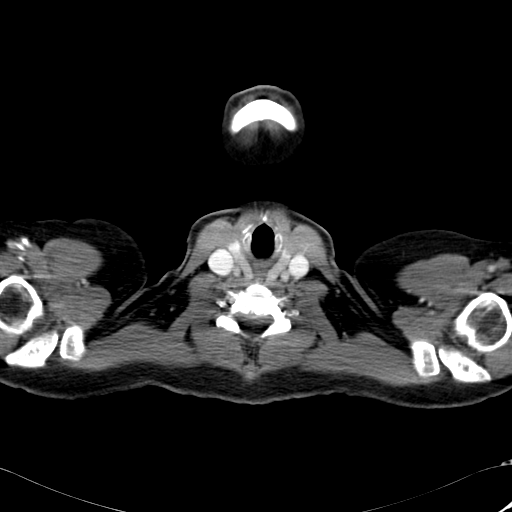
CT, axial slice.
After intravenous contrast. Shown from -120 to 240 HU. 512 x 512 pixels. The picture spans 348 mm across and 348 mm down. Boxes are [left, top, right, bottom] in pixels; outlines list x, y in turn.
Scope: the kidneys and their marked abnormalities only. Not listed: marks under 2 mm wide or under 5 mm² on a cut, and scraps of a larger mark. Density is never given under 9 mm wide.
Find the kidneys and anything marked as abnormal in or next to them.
No kidney is on this slice, which lies about 28 cm above the level of the kidneys.